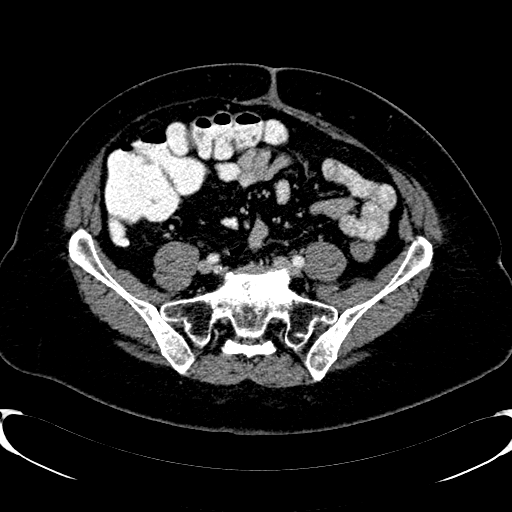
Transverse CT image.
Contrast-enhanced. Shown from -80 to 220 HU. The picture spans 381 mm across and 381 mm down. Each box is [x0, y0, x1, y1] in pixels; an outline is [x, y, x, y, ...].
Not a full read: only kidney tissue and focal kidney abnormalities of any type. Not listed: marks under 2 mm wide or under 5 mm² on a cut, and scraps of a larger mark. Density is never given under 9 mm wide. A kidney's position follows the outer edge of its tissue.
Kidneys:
The slice lies below the level of the kidneys, by about 6 cm; no kidney tissue is cut.